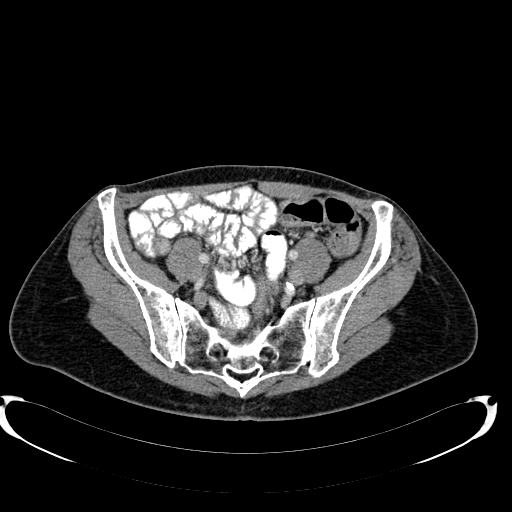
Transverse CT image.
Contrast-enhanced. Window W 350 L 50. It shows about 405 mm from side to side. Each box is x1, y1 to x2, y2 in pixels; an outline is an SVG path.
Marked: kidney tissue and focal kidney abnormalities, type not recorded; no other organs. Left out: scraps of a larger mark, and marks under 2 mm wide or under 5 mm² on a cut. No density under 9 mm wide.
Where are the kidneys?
This slice is roughly 9 cm below the level of the kidney and shows no kidney.
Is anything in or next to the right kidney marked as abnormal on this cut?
No.
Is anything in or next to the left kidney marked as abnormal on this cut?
No.